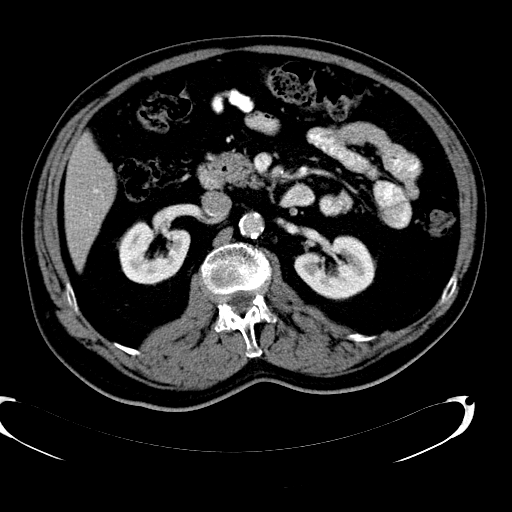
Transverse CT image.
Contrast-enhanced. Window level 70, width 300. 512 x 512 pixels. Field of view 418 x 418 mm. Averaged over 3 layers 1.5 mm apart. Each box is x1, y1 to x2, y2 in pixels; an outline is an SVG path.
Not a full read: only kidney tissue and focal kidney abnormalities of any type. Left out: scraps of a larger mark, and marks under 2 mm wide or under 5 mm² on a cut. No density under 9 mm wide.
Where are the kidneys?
The right renal parenchyma is at x1=118 y1=221 x2=192 y2=286. Left kidney tissue: x1=292 y1=234 x2=377 y2=301, cut through its interpolar region.
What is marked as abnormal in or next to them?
No focal abnormality is marked in either kidney on this image.